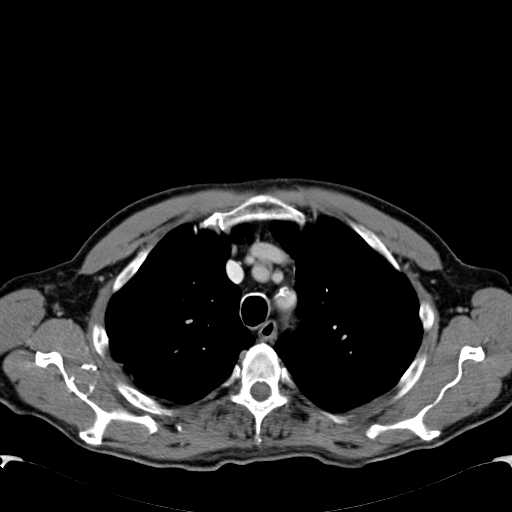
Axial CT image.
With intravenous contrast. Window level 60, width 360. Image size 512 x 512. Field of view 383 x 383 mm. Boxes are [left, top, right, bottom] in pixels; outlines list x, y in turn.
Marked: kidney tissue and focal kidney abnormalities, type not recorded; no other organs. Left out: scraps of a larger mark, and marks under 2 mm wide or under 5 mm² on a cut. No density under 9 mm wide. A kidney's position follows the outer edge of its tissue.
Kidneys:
The slice lies above the level of the kidneys, by about 20 cm; no kidney tissue is cut.